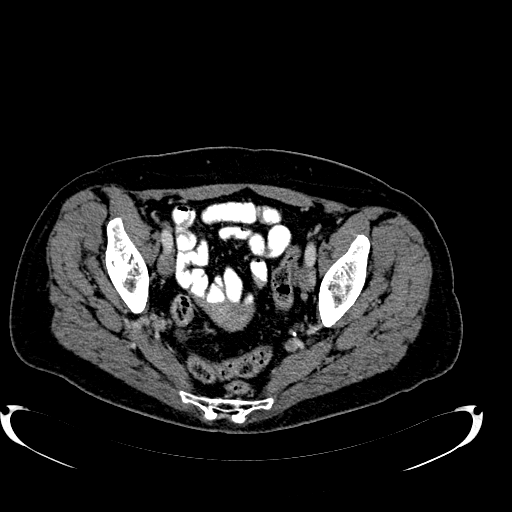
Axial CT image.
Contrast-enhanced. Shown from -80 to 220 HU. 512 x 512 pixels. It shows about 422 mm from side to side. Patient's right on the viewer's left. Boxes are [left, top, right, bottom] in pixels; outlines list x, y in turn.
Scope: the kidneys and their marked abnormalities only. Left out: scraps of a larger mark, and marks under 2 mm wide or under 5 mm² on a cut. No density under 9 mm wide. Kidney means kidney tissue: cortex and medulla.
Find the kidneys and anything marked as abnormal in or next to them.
No kidney is on this slice, which lies roughly 14 cm below the level of the kidneys.